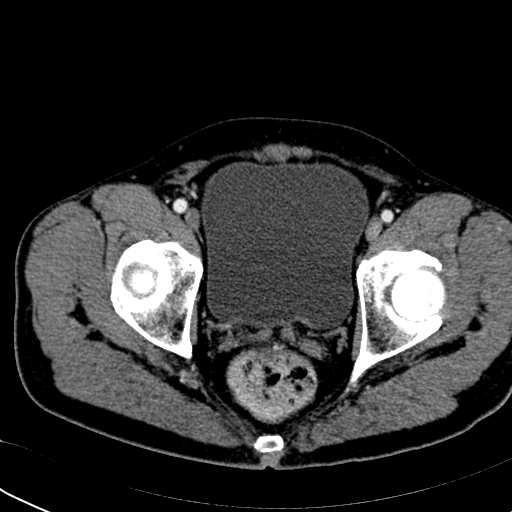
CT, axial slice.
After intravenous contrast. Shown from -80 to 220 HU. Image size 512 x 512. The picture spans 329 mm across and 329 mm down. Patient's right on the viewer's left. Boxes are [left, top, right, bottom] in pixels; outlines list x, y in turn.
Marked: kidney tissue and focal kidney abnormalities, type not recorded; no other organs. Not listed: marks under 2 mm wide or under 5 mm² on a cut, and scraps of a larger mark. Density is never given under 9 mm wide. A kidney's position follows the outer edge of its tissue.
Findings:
This slice is about 16 cm below the level of the kidney and shows no kidney.